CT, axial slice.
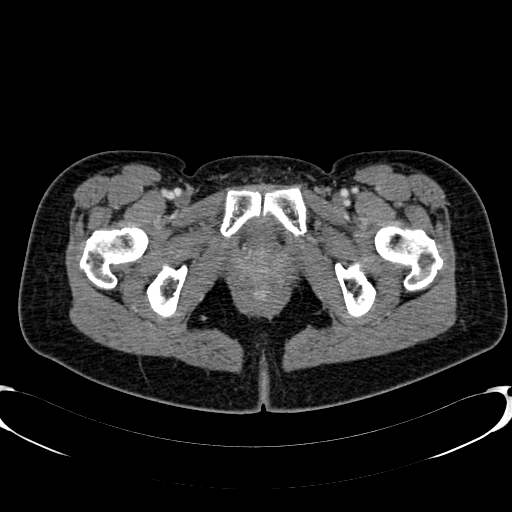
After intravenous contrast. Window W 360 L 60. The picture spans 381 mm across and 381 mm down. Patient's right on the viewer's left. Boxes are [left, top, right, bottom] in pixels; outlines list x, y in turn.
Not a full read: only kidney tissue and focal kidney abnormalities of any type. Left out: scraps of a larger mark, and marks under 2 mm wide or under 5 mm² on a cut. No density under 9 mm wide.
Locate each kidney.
This slice is roughly 18 cm below the level of the kidneys and shows no kidney.
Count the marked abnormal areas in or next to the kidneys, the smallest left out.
None.